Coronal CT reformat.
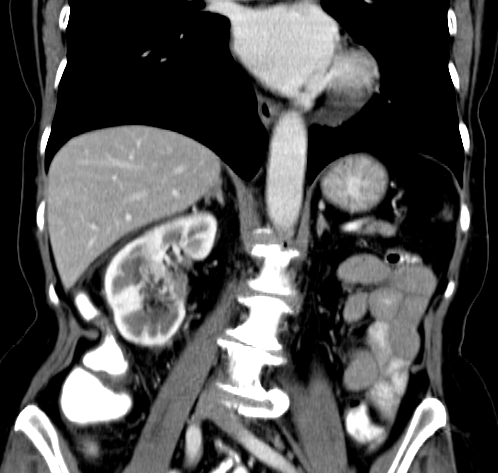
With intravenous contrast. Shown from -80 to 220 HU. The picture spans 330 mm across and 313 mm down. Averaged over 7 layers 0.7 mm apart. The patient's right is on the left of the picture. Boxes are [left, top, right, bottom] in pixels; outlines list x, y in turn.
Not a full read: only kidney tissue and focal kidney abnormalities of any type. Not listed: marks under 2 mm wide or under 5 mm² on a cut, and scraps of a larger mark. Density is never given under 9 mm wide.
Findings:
Right kidney [102, 210, 219, 351]. The left renal fossa holds no kidney.